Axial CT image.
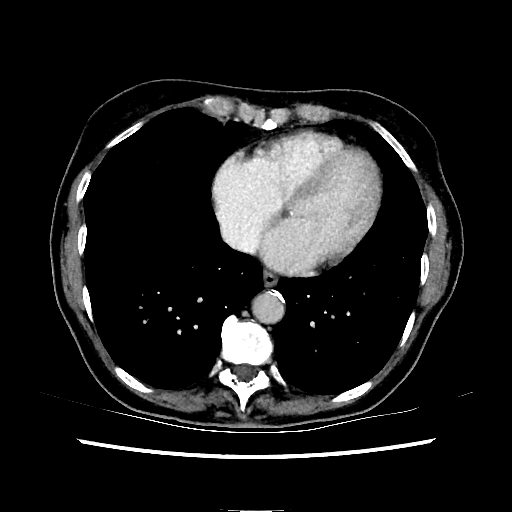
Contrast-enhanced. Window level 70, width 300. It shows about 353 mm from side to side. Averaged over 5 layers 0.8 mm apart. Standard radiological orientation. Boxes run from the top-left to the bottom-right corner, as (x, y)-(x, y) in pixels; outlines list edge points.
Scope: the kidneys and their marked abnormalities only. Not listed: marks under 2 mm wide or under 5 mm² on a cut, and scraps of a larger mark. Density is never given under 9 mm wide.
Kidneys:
No kidney is on this slice, which lies about 8 cm above the level of the kidneys.